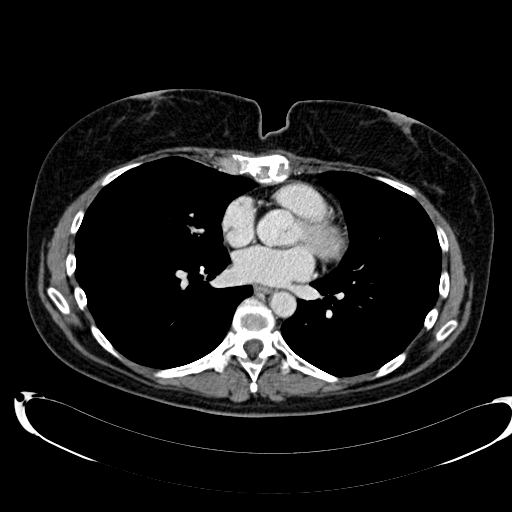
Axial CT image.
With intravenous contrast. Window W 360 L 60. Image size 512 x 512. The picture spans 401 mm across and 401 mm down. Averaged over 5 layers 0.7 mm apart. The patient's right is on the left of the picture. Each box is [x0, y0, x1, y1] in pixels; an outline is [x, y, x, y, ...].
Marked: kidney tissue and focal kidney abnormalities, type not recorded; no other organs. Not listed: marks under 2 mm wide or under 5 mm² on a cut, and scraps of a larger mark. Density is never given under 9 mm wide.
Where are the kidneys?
No kidney is on this slice, which lies about 12 cm above the level of the kidneys.
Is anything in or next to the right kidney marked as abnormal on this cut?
No.
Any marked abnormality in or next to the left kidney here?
No.